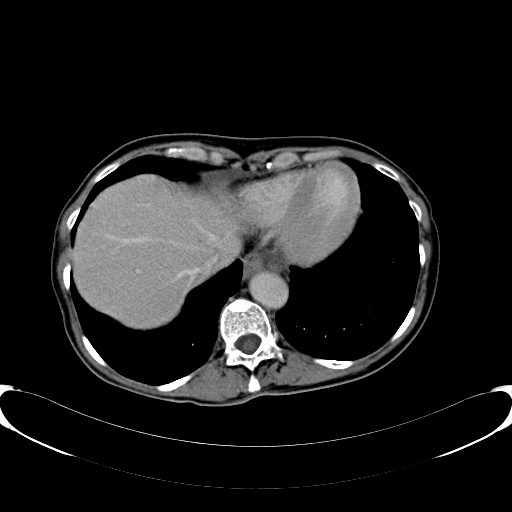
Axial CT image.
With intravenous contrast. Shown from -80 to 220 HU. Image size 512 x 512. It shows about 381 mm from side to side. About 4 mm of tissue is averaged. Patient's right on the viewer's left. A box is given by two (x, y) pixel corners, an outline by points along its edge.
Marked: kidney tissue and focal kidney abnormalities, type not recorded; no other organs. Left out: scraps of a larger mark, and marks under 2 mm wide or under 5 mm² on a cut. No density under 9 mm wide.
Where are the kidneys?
This slice is about 4 cm above the level of the kidneys and shows no kidney.
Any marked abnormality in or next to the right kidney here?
No.
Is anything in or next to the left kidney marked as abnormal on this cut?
No.